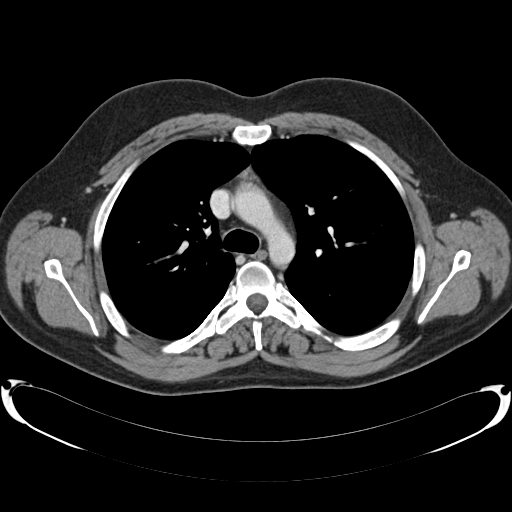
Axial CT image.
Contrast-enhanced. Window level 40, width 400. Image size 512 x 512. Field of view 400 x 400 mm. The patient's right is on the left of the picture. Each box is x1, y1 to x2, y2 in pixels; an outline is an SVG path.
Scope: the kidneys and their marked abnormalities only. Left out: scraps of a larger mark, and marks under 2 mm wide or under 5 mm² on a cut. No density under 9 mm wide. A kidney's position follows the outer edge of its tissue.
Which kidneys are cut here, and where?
The slice lies above the level of the kidneys, by roughly 20 cm; no kidney tissue is cut.
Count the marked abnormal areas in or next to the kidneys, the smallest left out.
None.